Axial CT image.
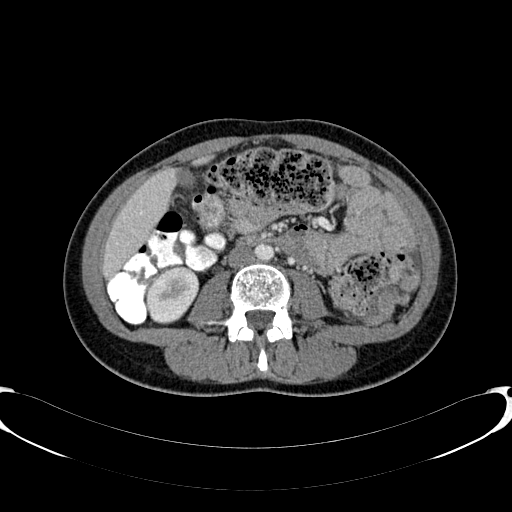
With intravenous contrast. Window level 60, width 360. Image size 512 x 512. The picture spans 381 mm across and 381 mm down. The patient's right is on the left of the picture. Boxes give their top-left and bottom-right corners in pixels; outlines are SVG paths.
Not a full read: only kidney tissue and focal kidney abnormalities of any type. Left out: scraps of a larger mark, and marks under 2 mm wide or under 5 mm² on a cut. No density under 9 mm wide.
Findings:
Right kidney tissue: outline M175 268H187L194 272L198 280V292L191 305L180 317L171 322H159L153 317L148 308V295L156 280L164 273Z; the slice crosses its lower pole. On the left, this cut meets only the focal abnormality; it joins the kidney tissue on other slices.
- Focal abnormality of the left kidney, at x1=343 y1=287 x2=349 y2=293; seen only at its margin on this cut.
No focal abnormality is recorded in the right kidney on this cut.